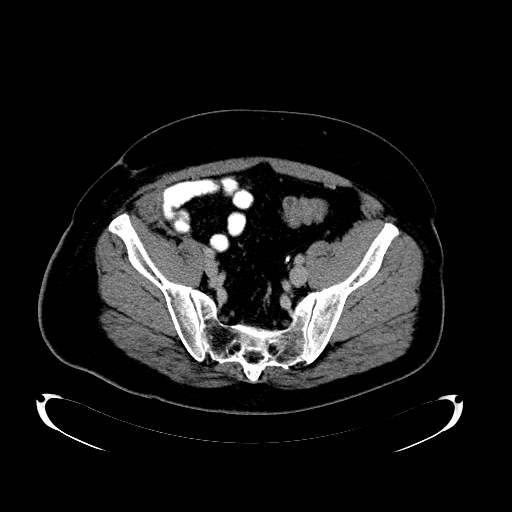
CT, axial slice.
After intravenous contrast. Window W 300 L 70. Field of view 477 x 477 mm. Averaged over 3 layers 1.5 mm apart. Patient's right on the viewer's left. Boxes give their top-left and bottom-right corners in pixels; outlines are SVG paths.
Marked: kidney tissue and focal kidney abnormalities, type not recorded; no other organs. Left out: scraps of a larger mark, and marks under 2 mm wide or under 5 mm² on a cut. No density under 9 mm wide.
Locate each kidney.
No kidney is on this slice, which lies about 13 cm below the level of the kidneys.
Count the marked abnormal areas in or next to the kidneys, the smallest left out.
None.